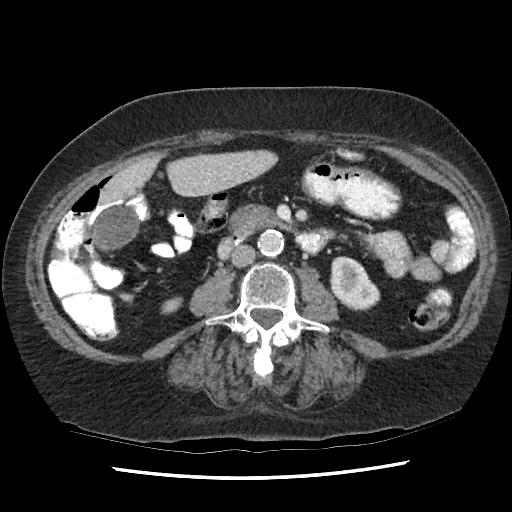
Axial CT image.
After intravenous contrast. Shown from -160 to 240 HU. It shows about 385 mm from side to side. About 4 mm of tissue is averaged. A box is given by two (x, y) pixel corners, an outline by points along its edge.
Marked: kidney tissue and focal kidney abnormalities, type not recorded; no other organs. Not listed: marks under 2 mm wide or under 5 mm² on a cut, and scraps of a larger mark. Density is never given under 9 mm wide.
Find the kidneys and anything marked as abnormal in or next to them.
Right kidney (162, 297)-(181, 315). Left kidney tissue: outline (336, 257) (348, 257) (357, 261) (364, 268) (370, 280) (380, 292) (381, 298) (370, 309) (352, 309) (334, 296) (331, 285) (331, 268) (332, 261), cut through its lower third.
No focal abnormality is marked in either kidney on this image.